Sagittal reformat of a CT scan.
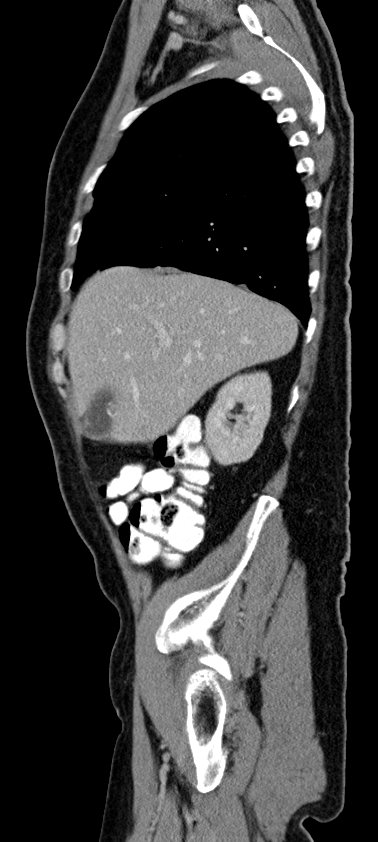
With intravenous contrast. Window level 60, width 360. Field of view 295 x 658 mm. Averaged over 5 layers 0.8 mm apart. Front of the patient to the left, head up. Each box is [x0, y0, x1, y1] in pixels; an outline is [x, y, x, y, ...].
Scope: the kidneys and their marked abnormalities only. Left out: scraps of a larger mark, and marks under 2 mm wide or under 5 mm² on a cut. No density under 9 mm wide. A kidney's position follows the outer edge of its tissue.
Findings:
Right kidney tissue: [203, 370, 274, 467].
No focal abnormality is marked in the right kidney on this image.